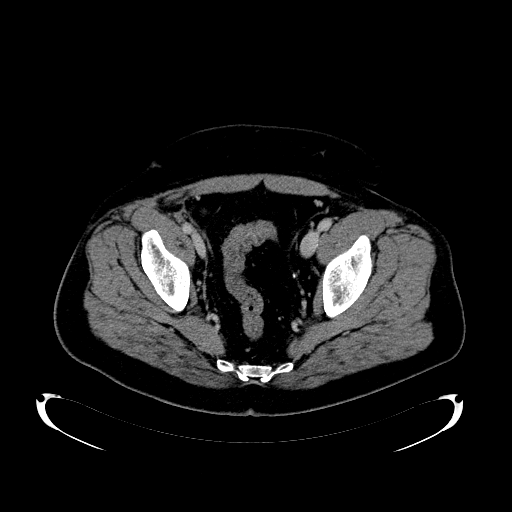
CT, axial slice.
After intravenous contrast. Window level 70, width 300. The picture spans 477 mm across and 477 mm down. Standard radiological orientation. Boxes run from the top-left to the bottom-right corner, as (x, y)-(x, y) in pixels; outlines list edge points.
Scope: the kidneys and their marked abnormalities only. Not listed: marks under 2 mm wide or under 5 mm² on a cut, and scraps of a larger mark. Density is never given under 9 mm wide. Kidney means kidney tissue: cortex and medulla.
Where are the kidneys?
This slice is about 16 cm below the level of the kidneys and shows no kidney.
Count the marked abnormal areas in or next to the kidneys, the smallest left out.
None.